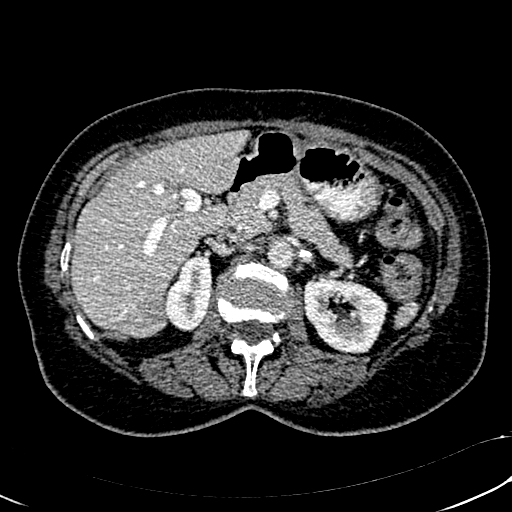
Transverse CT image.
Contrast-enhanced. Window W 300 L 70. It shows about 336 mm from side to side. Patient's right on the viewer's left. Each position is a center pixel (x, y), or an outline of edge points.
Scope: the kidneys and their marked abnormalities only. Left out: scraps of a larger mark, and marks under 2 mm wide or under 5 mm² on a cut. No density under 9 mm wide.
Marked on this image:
Right kidney tissue: outline (193, 257) (203, 257) (209, 260) (212, 277) (212, 294) (210, 295) (209, 306) (206, 315) (197, 329) (181, 331) (171, 323) (166, 315) (166, 299) (167, 294) (170, 291) (172, 285) (178, 280) (179, 271); the slice crosses its upper pole. Left kidney tissue: outline (320, 279) (329, 279) (342, 284) (360, 283) (381, 297) (389, 307) (387, 316) (370, 349) (362, 353) (343, 352) (330, 347) (320, 338) (313, 324) (307, 319) (306, 310) (304, 306) (305, 287) (311, 280).
No lesion is recorded in either kidney on this cut.